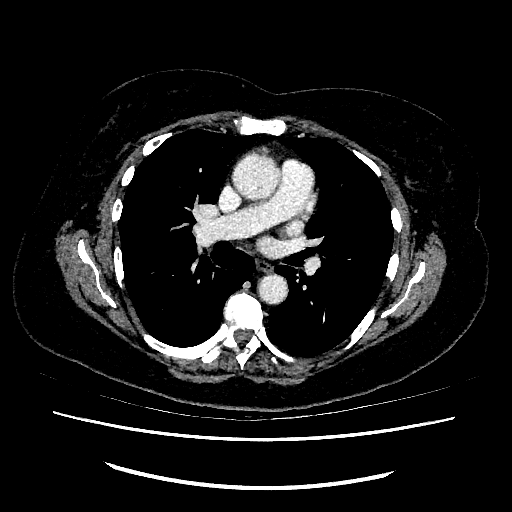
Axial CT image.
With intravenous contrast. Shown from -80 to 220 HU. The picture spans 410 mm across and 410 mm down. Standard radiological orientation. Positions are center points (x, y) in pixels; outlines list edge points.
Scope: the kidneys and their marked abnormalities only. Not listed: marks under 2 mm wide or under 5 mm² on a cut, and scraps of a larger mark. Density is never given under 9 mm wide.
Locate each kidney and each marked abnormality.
The slice lies above the level of the kidneys, by roughly 13 cm; no kidney tissue is cut.